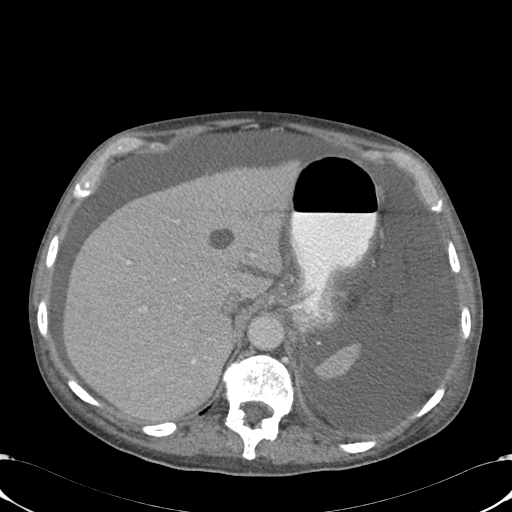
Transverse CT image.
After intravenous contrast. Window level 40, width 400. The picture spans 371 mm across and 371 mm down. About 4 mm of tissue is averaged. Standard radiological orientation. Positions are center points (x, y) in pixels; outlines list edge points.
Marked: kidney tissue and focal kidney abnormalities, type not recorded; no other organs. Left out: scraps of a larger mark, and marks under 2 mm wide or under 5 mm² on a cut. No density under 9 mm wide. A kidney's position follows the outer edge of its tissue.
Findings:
This slice is about 4 cm above the level of the kidneys and shows no kidney.